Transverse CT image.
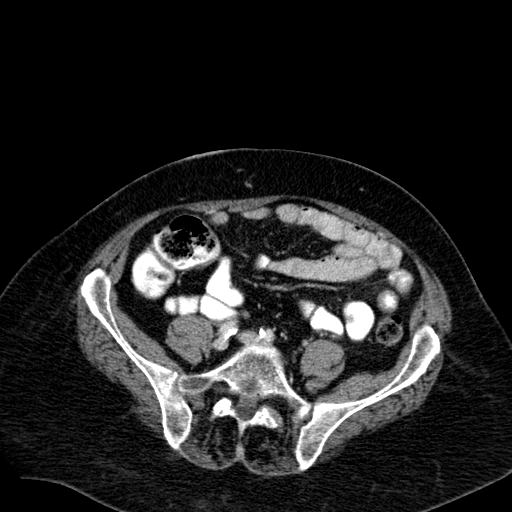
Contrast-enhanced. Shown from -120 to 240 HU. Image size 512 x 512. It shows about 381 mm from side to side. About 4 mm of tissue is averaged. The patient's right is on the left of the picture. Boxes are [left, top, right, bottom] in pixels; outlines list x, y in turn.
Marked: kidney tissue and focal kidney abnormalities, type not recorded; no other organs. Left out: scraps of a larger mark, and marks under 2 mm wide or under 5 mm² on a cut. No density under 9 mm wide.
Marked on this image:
The slice lies below the level of the kidneys, by roughly 5 cm; no kidney tissue is cut.